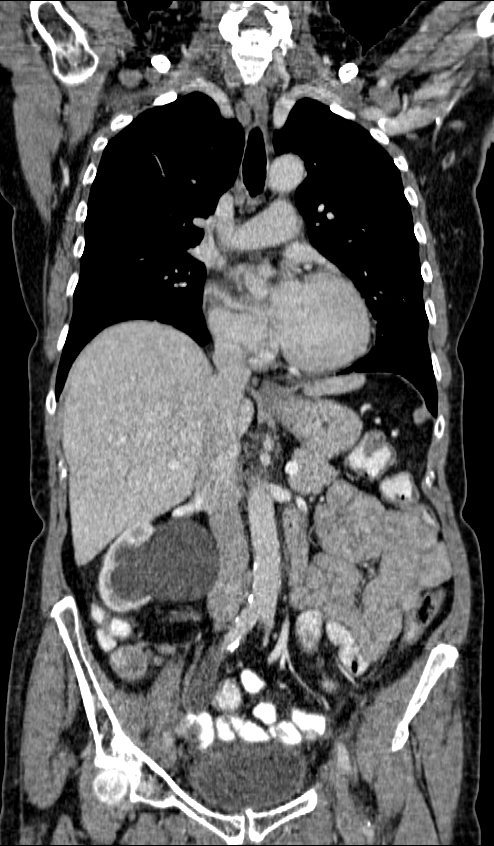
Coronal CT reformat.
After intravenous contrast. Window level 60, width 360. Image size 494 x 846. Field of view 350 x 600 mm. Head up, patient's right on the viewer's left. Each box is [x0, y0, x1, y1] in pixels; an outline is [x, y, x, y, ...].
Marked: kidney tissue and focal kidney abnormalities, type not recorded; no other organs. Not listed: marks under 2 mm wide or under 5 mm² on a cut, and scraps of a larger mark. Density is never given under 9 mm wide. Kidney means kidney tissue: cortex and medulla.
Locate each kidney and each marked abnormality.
The right renal parenchyma is at [97, 518, 155, 613]. No left kidney on this image.
The right kidney shows no marked abnormality here.